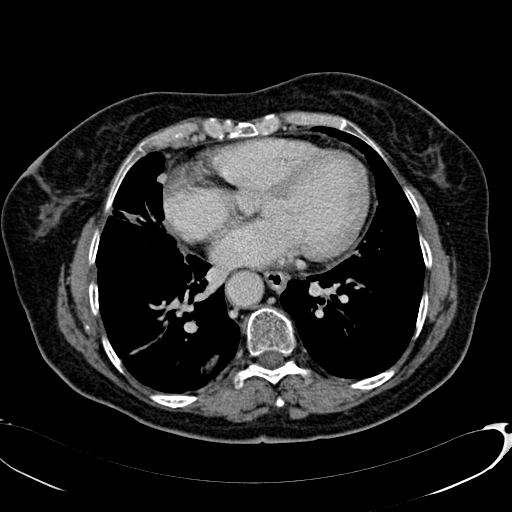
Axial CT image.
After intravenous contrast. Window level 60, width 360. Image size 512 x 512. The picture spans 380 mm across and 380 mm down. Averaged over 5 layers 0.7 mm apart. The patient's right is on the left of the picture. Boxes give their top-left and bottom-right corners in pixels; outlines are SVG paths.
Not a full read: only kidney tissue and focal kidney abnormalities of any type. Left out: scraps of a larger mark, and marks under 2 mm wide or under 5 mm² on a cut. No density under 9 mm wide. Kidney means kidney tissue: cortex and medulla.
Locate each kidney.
No kidney is on this slice, which lies roughly 10 cm above the level of the kidneys.
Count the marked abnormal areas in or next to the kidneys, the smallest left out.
None.